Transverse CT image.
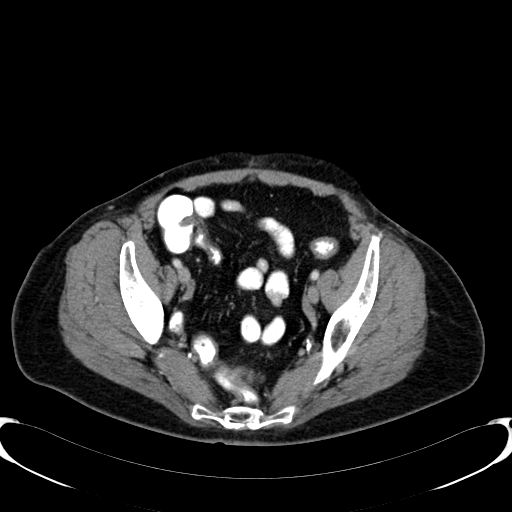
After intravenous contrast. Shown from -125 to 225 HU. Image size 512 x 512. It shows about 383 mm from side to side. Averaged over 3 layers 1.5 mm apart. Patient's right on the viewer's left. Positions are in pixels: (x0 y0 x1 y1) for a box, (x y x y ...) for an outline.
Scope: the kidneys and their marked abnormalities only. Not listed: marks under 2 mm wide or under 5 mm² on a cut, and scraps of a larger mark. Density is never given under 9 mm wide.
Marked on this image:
The slice lies below the level of the kidneys, by roughly 11 cm; no kidney tissue is cut.